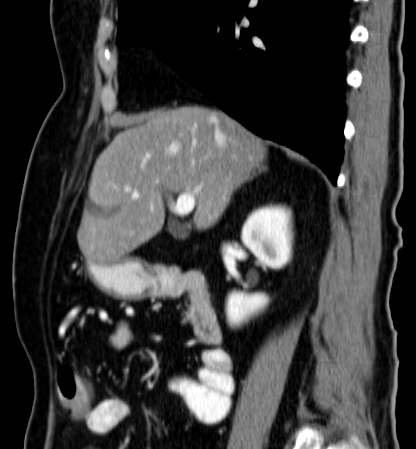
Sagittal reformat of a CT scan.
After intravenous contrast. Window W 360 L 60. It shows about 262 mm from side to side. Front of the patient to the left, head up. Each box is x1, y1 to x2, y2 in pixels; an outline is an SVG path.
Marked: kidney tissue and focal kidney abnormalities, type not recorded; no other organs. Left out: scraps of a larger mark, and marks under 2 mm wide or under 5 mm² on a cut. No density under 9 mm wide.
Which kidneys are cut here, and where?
Right kidney tissue: in two parts, outline M233 293H241L247 295H253L260 293L265 296L266 305L257 312L250 316L245 317L241 323L233 324L230 322L228 318L227 311L229 296Z and outline M266 207L285 208L288 212V217L290 219L289 250L291 256L288 262L278 270L272 269L258 259L251 252L242 239L243 229L251 215L259 209Z.
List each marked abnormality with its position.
No focal abnormality is recorded in the right kidney on this cut.